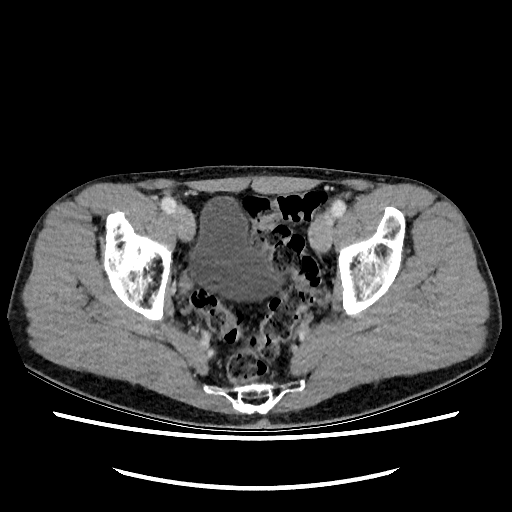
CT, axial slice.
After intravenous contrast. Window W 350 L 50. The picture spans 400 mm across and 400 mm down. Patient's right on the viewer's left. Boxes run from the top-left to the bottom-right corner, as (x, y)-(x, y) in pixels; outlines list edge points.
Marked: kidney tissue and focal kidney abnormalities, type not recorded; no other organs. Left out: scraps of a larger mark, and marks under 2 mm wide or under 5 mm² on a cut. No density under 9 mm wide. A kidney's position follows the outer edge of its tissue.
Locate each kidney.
The slice lies below the level of the kidneys, by about 16 cm; no kidney tissue is cut.
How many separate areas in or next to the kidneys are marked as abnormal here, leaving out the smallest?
None.